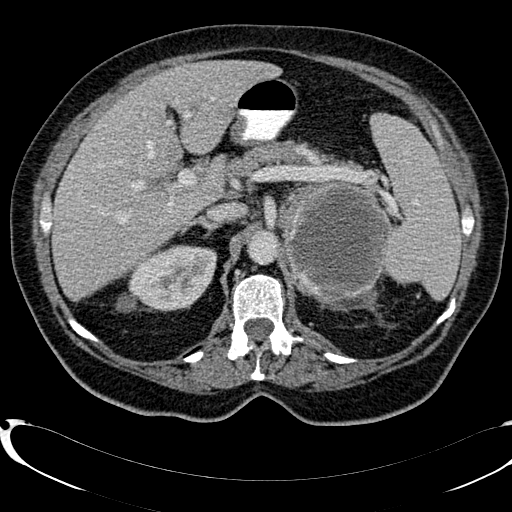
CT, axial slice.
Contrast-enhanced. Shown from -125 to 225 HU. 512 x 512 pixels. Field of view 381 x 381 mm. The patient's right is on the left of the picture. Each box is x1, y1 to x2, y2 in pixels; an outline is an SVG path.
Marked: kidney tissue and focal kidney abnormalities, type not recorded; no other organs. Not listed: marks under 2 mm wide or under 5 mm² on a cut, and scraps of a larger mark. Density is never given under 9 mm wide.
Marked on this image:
Right kidney x1=128 y1=244 x2=219 y2=312, cut through its upper pole. No left kidney tissue is outlined on this cut, only the mass.
The right kidney has a focal lesion of 1.5 x 1.2 cm, lateral part, at x1=117 y1=290 x2=136 y2=312; about 20 HU inside, lower than the kidney tissue beside it (about 125 HU). Mass next to the left kidney, 9.0 x 7.7 cm, outline M328 182L346 184L370 197L383 215L387 222L388 228L387 238L385 241L384 250L380 263V269L371 285L351 297L343 298L337 302L332 303L320 301L314 295L307 284L295 272L291 265L285 247L284 232L286 226L287 211L294 201L305 191L317 185Z; more likely arising from the adrenal gland than from the kidney; about 30 HU inside.
Impression: one marked focal lesion and a mass next to the left kidney on this image.